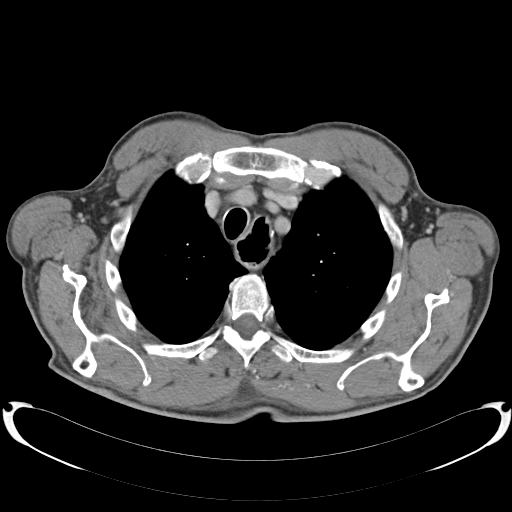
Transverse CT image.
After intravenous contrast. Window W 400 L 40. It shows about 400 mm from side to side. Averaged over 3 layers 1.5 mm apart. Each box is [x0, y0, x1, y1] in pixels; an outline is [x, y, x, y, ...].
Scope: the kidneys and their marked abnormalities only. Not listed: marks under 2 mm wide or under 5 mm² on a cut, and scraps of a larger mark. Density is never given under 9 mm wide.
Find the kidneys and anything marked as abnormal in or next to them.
This slice is about 17 cm above the level of the kidneys and shows no kidney.